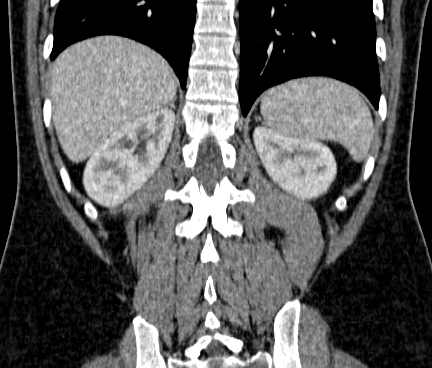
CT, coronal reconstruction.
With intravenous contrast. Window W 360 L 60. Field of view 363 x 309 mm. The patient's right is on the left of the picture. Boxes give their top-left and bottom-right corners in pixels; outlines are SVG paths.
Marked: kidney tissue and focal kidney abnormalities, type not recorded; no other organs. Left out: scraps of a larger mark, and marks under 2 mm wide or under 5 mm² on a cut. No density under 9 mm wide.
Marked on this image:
Right kidney x1=82 y1=109 x2=177 y2=211. The left renal parenchyma is at x1=251 y1=125 x2=339 y2=202.
No focal abnormality is marked in either kidney on this image.